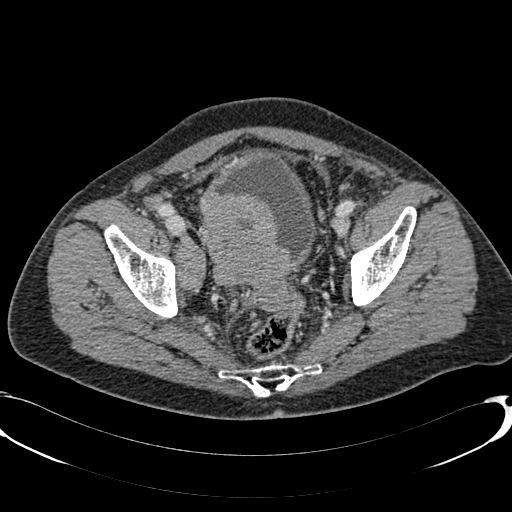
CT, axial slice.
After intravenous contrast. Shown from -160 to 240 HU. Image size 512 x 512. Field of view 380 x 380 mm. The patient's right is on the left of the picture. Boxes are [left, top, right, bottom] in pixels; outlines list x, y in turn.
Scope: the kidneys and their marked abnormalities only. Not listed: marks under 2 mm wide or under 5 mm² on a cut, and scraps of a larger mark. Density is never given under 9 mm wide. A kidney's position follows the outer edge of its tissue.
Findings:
No kidney is on this slice, which lies about 13 cm below the level of the kidneys.